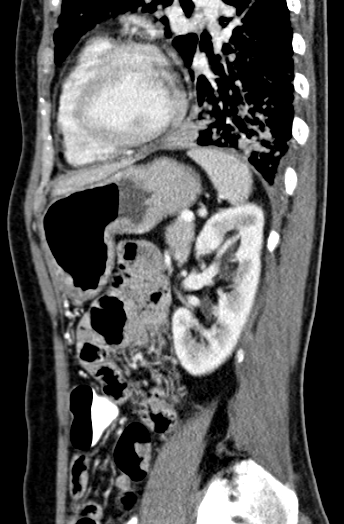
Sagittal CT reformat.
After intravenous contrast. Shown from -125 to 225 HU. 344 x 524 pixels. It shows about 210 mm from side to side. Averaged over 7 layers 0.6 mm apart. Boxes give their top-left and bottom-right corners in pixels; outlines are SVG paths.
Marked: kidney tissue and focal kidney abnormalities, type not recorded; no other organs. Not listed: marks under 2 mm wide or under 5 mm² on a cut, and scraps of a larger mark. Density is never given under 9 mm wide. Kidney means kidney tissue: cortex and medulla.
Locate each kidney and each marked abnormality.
Left kidney tissue: x1=170 y1=201 x2=266 y2=377.
No focal abnormality is marked in the left kidney on this image.